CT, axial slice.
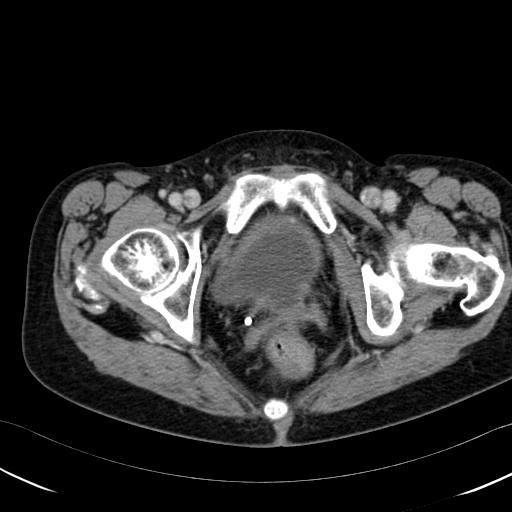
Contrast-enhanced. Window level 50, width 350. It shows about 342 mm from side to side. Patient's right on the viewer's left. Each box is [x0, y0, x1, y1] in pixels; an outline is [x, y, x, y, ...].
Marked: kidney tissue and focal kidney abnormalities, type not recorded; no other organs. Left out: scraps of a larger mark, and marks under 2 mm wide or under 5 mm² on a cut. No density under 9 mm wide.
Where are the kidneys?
This slice is roughly 15 cm below the level of the kidneys and shows no kidney.
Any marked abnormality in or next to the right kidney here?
No.
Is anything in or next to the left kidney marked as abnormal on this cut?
No.